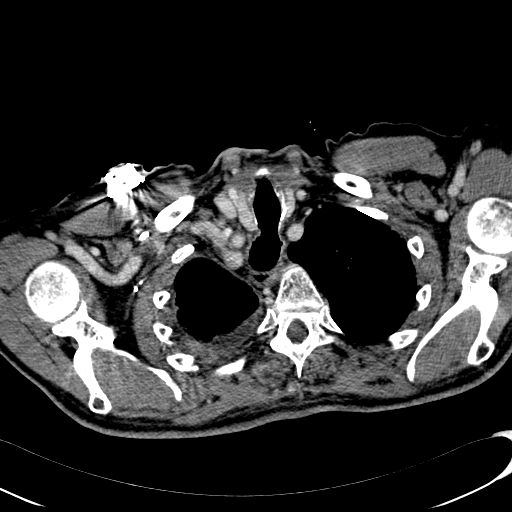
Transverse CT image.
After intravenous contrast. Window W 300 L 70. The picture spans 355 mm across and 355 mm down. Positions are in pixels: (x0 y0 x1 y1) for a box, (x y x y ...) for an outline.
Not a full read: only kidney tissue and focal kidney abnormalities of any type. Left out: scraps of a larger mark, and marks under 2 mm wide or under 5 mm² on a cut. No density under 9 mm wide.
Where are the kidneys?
The slice lies above the level of the kidneys, by about 23 cm; no kidney tissue is cut.
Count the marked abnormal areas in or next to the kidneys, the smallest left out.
None.